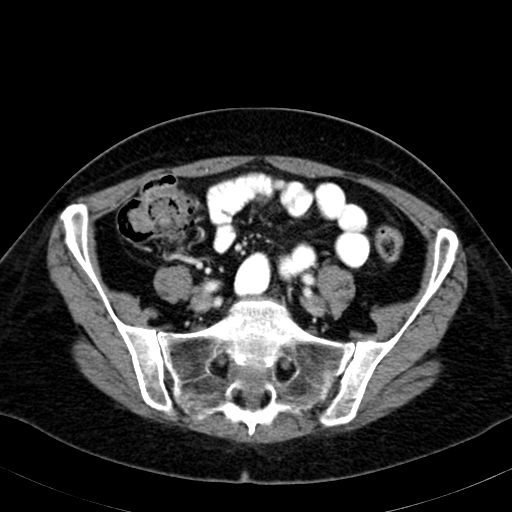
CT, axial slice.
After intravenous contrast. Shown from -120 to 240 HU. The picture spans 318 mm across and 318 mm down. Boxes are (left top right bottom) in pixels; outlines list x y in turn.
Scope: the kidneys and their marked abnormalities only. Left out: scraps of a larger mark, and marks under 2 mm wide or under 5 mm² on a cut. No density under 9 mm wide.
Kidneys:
The slice lies below the level of the kidneys, by about 9 cm; no kidney tissue is cut.